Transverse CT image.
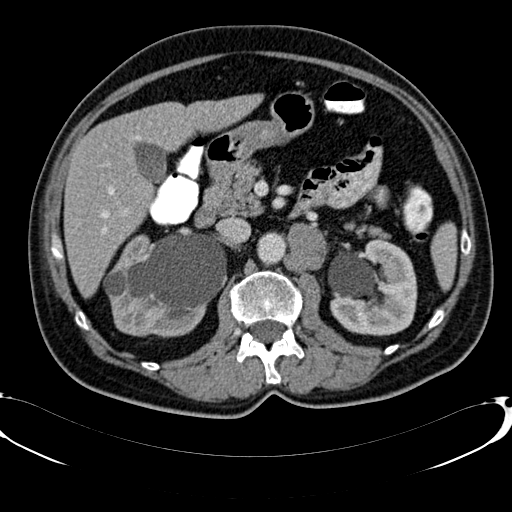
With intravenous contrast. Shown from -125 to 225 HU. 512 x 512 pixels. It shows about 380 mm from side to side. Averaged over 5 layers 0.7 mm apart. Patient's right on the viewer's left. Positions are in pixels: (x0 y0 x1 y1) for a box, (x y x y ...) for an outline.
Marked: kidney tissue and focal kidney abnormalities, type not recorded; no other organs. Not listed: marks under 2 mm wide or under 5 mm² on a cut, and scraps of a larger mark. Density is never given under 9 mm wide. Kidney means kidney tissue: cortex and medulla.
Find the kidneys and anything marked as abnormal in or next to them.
Right kidney tissue: in two parts, outline (127 282 131 293 149 305 158 305 164 307 171 313 181 313 189 308 202 305 205 306 204 315 193 329 181 335 142 336 127 334 116 325 112 313 111 301 108 296 121 295 127 287) and outline (139 235 145 235 149 238 150 245 152 248 151 252 146 254 132 267 128 280 123 273 120 271 112 273 120 259 126 245 132 239), at the level of its middle third. The left renal parenchyma is at (328 238 419 337), at the level of its middle third.
| Finding | Site and notes | Size | Density | Location |
|---|---|---|---|---|
| focal lesion, right kidney | anterolateral part | 20 mm | attenuation near 5 HU, close to water in density | outline (117 271 123 272 124 275 127 278 127 284 126 285 127 288 122 295 120 296 112 296 111 295 108 296 106 293 106 288 104 286 104 280 109 272 114 273) |
No focal abnormality is marked in the left kidney on this image.